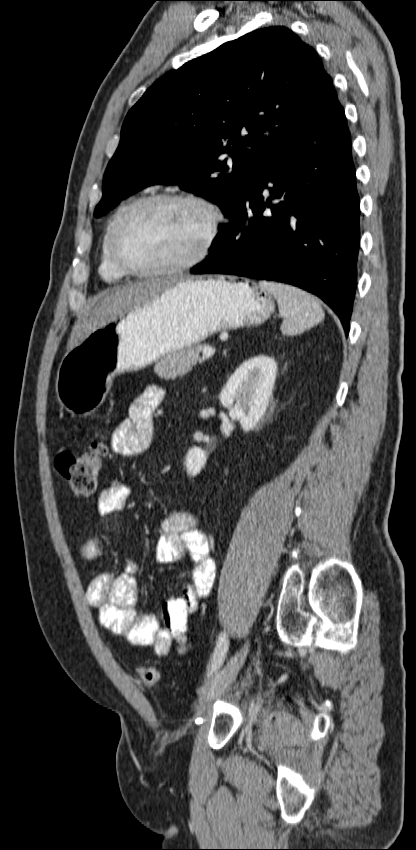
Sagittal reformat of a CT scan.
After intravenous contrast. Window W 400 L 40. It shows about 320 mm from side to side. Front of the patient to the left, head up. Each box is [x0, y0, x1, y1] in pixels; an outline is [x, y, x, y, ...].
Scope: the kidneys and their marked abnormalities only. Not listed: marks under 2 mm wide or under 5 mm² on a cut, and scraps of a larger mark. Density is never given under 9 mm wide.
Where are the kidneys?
Left kidney tissue: in two parts, outline [193, 448, 199, 448, 205, 453, 205, 463, 202, 465, 199, 472, 194, 475, 190, 472, 190, 469, 186, 464, 187, 458, 190, 455, 190, 452] and outline [258, 355, 268, 355, 275, 359, 277, 366, 276, 382, 274, 385, 275, 388, 264, 413, 257, 423, 252, 429, 245, 429, 237, 419, 233, 419, 231, 414, 220, 401, 220, 394, 223, 386, 242, 363].
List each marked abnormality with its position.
The left kidney shows no marked focal lesion here.